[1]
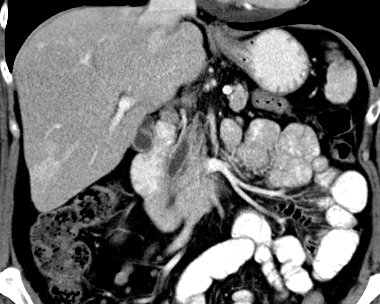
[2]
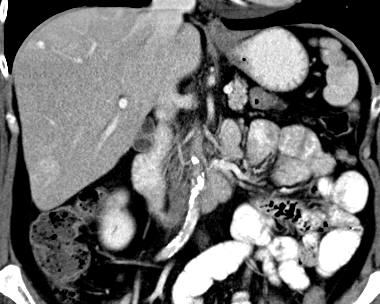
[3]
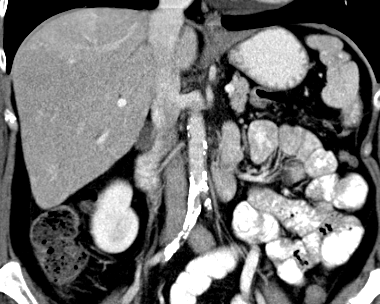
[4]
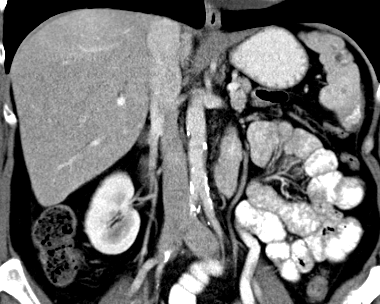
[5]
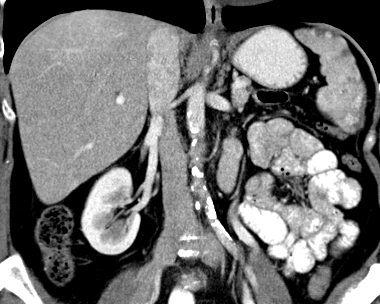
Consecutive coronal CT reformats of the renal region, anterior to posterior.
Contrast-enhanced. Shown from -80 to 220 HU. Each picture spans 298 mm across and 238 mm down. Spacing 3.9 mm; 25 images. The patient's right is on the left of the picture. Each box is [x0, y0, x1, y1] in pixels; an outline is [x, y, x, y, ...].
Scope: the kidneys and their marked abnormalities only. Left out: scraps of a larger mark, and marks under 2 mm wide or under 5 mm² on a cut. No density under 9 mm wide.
Right kidney: first seen on image 2. Images 1 to 5: no focal lesion recorded.
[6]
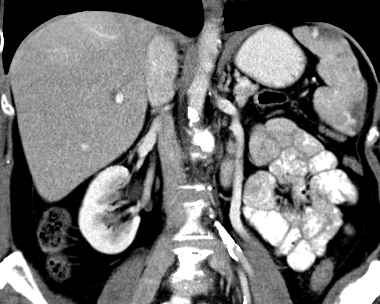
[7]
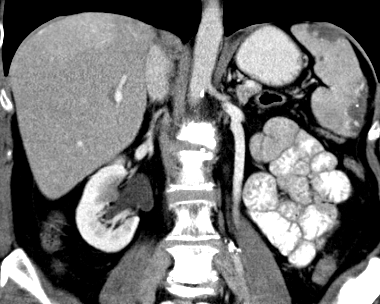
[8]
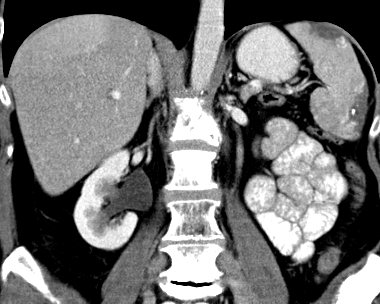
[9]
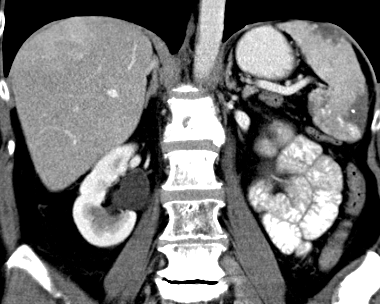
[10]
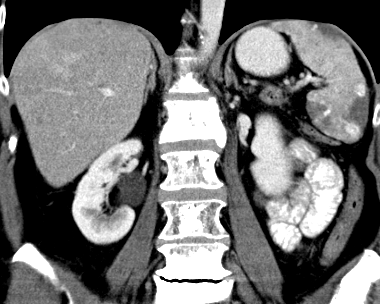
The left kidney comes into view on image 9. On image 8, right kidney [72, 148, 139, 251]. No focal lesion is marked on images 6 to 10.
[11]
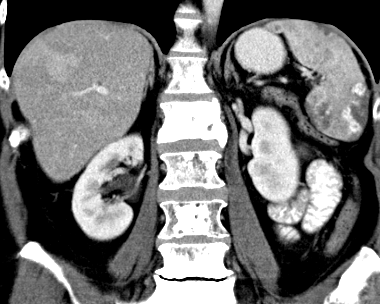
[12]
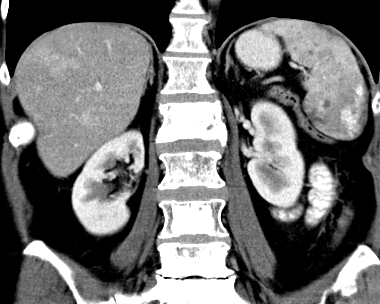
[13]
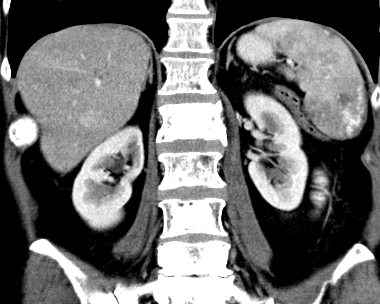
On image 12, right kidney [70, 130, 147, 235] and left kidney [245, 100, 307, 208]. Images 11 to 13: no focal lesion recorded.
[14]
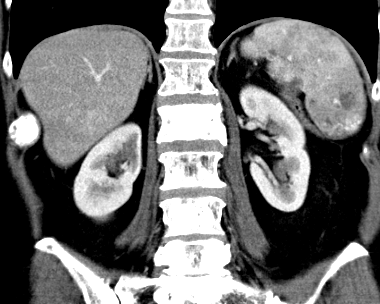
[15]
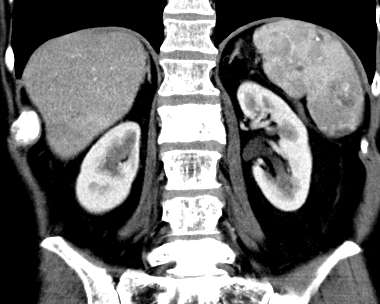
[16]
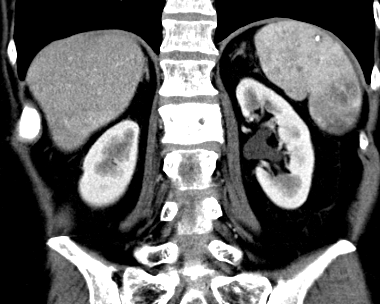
Image 16: right kidney [78, 118, 141, 207] and left kidney [234, 77, 317, 210]. Images 14 to 16: no focal lesion recorded.
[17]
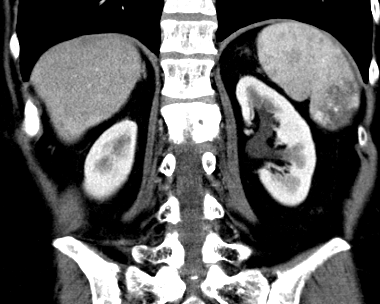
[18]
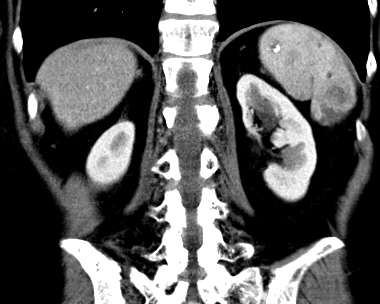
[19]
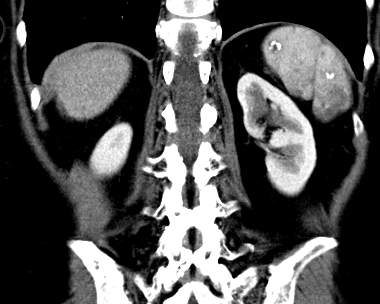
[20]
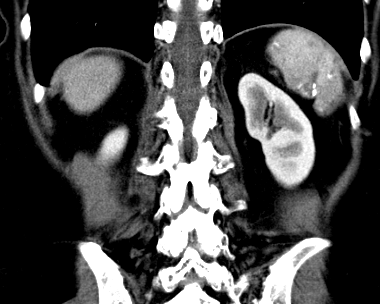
Image 18: right kidney [85, 118, 136, 189] and left kidney [234, 73, 319, 201]. Images 17 to 20: no focal lesion recorded. The right kidney ends on image 20.
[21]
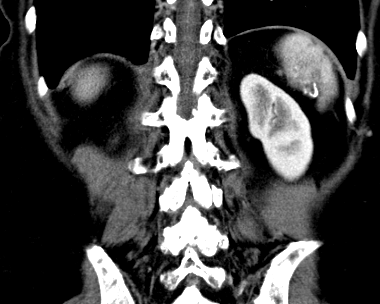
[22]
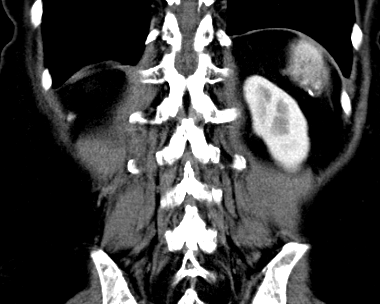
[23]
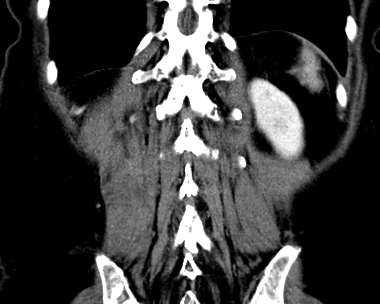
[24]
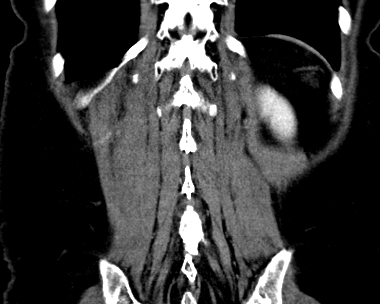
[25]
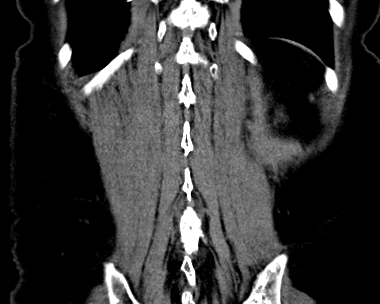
On image 21, left kidney [240, 72, 315, 178]. Images 21 to 25: no focal lesion recorded. Left kidney: last seen on image 24.
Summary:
The right kidney measures about 12 cm from pole to pole (tissue volume about 130 mL), with no marked focal lesions.
Left kidney: about 11.5 cm long, about 140 mL of kidney tissue, no marked focal lesions.